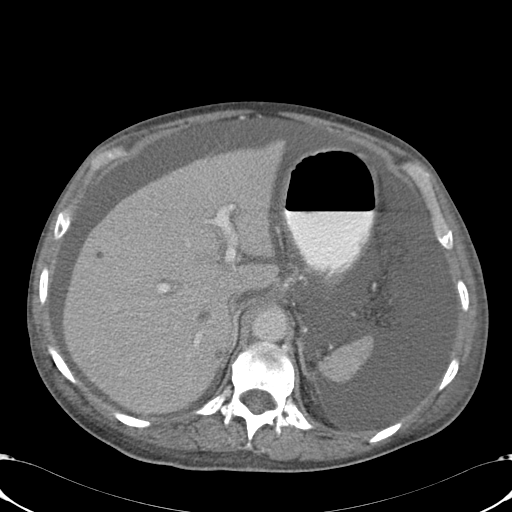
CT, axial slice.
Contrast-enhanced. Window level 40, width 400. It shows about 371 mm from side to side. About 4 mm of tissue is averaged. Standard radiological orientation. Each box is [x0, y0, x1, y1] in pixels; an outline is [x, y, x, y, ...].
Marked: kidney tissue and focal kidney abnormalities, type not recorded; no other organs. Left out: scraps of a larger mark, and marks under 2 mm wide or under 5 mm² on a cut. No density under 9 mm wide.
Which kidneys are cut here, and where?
The slice lies above the level of the kidneys, by roughly 3 cm; no kidney tissue is cut.
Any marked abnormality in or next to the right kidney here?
No.
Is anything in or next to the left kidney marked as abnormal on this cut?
No.